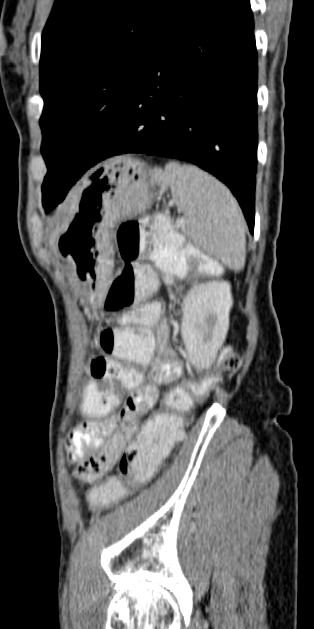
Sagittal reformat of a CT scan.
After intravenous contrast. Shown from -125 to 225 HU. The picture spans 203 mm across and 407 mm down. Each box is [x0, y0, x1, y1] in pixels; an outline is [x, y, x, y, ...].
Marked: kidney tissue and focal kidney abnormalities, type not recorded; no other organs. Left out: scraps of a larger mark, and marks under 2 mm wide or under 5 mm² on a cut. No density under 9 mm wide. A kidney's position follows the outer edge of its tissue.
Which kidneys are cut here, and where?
The left renal parenchyma is at [180, 279, 233, 369].
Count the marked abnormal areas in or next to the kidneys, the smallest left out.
None.
No abnormality is recorded in the left kidney on this cut.